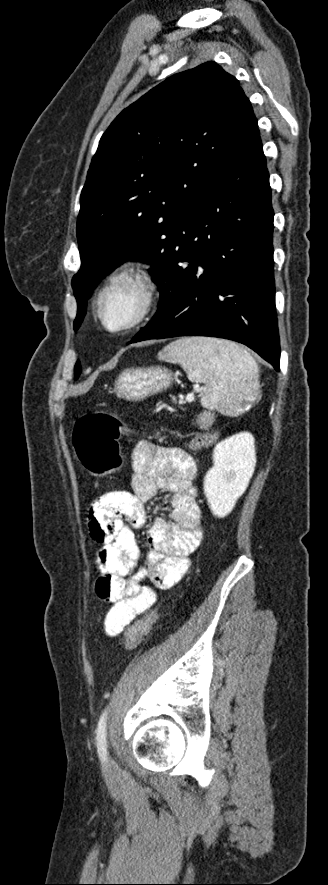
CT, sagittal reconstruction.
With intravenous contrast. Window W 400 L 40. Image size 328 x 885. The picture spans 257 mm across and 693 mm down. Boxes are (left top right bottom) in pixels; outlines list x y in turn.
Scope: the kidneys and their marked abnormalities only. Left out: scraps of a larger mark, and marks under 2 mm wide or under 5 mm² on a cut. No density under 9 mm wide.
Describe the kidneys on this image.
Left kidney tissue: (202 431 258 518).
No focal lesion is recorded in the left kidney on this cut.